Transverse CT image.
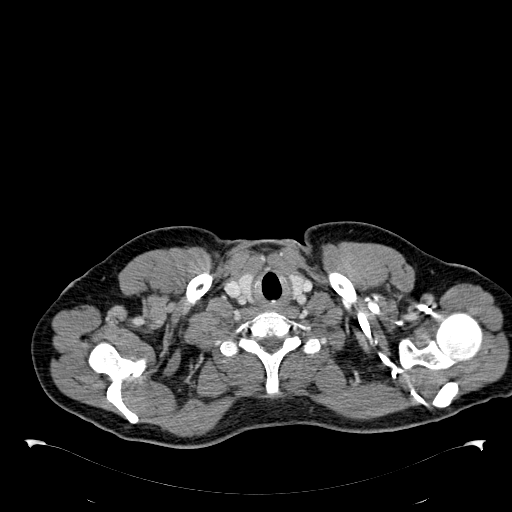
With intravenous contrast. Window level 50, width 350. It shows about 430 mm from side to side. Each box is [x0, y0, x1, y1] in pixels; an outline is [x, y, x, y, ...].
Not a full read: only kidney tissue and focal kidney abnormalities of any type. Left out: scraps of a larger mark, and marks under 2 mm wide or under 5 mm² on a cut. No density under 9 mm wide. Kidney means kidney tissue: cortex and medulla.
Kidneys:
The slice lies above the level of the kidneys, by roughly 27 cm; no kidney tissue is cut.